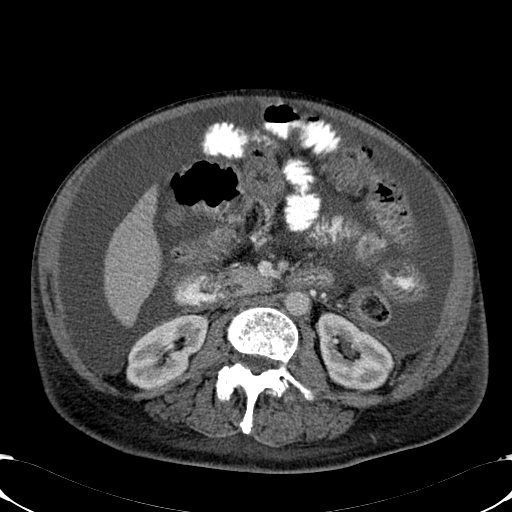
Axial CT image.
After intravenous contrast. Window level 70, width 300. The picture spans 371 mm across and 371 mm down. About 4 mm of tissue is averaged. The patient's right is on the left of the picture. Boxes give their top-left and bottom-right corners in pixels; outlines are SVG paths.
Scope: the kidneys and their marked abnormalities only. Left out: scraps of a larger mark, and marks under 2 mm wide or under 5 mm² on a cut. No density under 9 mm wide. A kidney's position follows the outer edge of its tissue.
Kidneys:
Right kidney tissue: x1=125 y1=314 x2=210 y2=394. The left renal parenchyma is at x1=316 y1=312 x2=394 y2=391.
No focal abnormality is marked in either kidney on this image.